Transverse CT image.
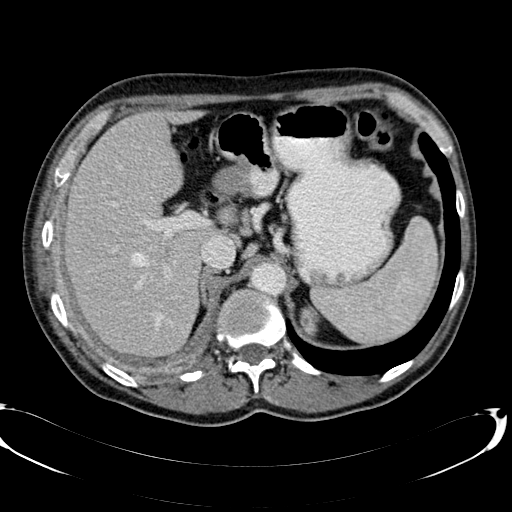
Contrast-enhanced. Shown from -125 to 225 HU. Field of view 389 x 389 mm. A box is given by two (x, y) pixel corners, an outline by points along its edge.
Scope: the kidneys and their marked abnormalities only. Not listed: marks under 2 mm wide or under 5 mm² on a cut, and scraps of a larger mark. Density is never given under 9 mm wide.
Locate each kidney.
The right kidney is not seen on this cut. Left kidney tissue: outline (304, 308) (312, 308) (316, 312) (317, 318) (319, 320) (317, 321) (317, 332) (315, 336) (313, 337) (308, 337) (303, 329) (304, 326) (308, 325) (310, 321) (309, 319) (307, 317) (305, 317) (303, 319) (303, 322) (300, 322) (301, 311), at the level of its upper pole.
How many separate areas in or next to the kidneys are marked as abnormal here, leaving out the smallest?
One.
Lesion of the left kidney, 7 x 5 mm, at (302, 316)-(311, 327).